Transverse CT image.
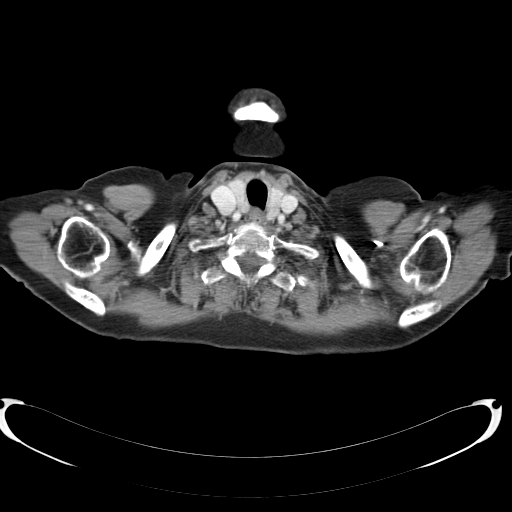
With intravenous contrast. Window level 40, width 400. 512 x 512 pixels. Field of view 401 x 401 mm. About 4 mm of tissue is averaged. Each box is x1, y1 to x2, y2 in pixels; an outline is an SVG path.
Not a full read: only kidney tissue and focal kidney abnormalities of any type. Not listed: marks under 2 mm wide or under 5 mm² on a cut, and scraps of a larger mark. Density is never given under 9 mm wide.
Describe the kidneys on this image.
No kidney is on this slice, which lies about 24 cm above the level of the kidneys.